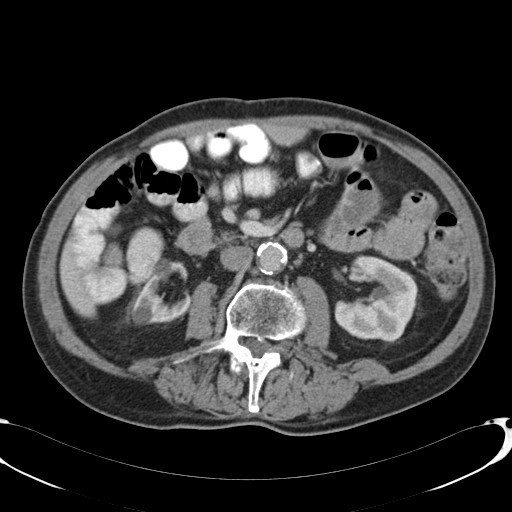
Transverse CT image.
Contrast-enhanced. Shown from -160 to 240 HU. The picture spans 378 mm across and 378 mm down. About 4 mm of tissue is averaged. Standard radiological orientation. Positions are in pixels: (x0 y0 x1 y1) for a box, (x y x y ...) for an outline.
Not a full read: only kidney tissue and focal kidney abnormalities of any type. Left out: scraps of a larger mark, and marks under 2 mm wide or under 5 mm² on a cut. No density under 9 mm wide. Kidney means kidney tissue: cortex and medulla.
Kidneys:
Right kidney tissue: in two parts, outline (153 274 158 276 169 275 161 286 158 293 159 297 166 304 176 303 184 296 190 297 190 305 185 313 181 316 166 322 150 323 153 313 148 306 140 305 133 310 137 299 141 295) and (168 260 186 278). Left kidney tissue: outline (360 256 377 257 378 259 385 260 388 263 396 265 402 271 412 276 414 282 416 283 416 286 418 287 418 294 416 296 416 306 414 307 412 317 410 318 408 324 406 325 404 333 402 334 400 339 396 341 385 341 381 339 362 339 361 337 351 335 342 326 337 324 335 318 337 302 343 301 348 303 362 303 363 305 367 306 376 301 378 298 380 298 386 290 380 283 378 283 372 278 362 275 361 273 351 271 352 264); the slice crosses its mid portion.
Abnormality of the right kidney, posterolateral part, 17 mm, at (132 304 154 327); average density 15 HU, close to water in density, hypodense to the adjacent parenchyma (110 HU). Abnormality of the right kidney, anterior part, 15 mm, at (151 258 173 277); attenuation near 15 HU, close to water in density.
No abnormality is recorded in the left kidney on this cut.
Impression: two marked abnormalities on this image.